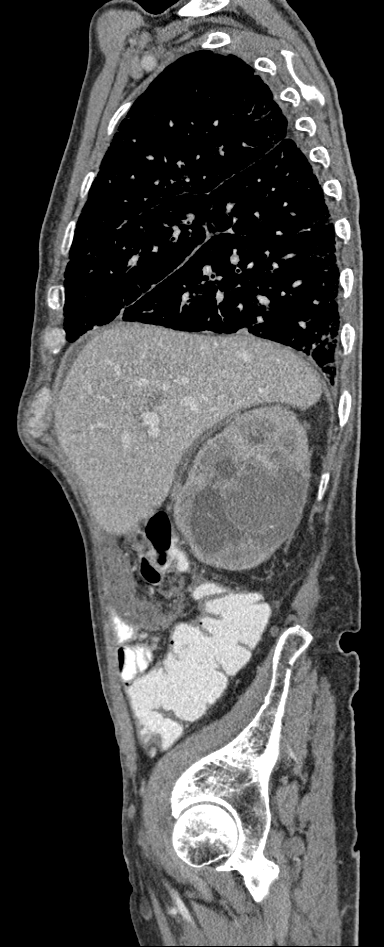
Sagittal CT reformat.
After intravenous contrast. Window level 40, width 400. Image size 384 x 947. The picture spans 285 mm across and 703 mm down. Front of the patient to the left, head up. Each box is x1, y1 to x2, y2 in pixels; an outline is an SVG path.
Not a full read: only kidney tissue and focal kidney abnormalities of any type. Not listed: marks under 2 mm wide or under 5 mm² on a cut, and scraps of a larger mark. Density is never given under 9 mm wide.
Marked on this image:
Right kidney tissue: outline M271 406H279L284 410L289 411L296 418L307 437L308 446L310 449V470L308 487L307 488L304 486L301 478L304 464L300 461L278 460L269 463H245L239 468L234 475H230L226 470L219 478H217L212 485L206 486L201 491L195 501L194 522L198 531L199 542L204 545V550L206 552H216L218 549L229 544L236 545L242 539L243 536L235 532V526L251 529H267V534L270 537L275 538H278L289 534L291 537L287 538L281 544L274 548L270 552V555L261 563L254 567L239 572L220 569L218 567H214L200 562L192 553L191 549L177 527L173 512V492L176 487L182 485L185 482L194 458L207 440L217 434L226 425L242 414L256 409Z.
71 by 58 mm lesion of the right kidney, posterior part, outline M277 460L302 461L304 463L301 477L304 485L308 491L303 496L302 499L301 514L298 527L293 530L289 535L280 538H271L267 536V531L265 529H250L234 526V521L222 511L223 502L221 496L212 487L214 480L216 478L231 477L243 463H268Z; attenuation near 30 HU.